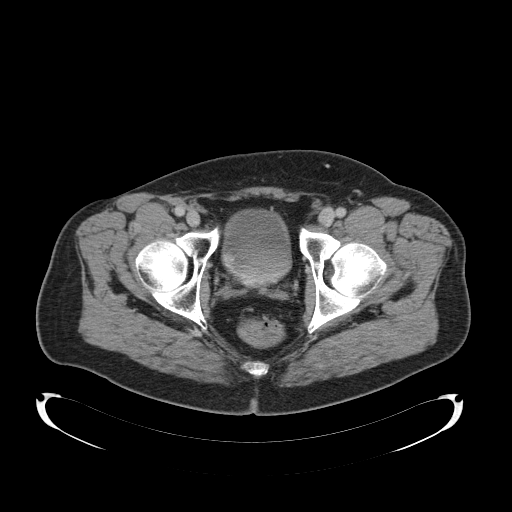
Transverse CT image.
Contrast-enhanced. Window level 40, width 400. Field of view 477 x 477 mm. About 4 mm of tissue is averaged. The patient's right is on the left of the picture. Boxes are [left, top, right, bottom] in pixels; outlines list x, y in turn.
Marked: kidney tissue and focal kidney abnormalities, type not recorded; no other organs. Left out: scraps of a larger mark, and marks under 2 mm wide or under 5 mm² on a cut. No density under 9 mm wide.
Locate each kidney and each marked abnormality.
No kidney is on this slice, which lies roughly 20 cm below the level of the kidneys.